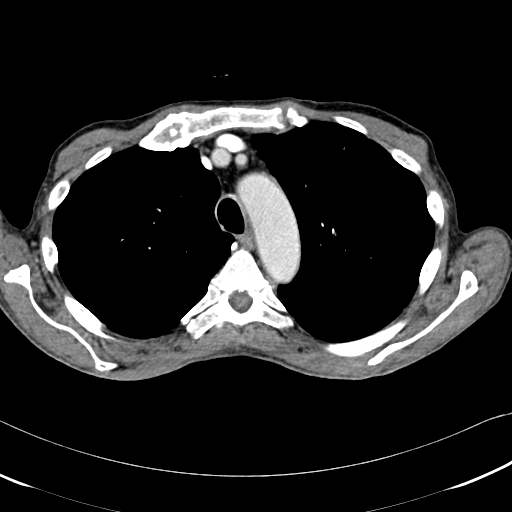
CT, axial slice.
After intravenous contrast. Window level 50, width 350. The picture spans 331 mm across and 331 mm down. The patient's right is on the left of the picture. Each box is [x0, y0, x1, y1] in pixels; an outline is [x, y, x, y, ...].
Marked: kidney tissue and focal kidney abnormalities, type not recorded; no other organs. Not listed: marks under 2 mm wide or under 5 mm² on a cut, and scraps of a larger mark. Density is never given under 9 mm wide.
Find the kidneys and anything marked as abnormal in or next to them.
The slice lies above the level of the kidneys, by about 17 cm; no kidney tissue is cut.